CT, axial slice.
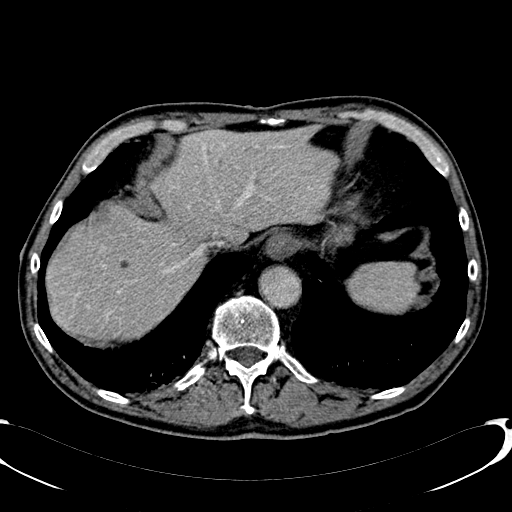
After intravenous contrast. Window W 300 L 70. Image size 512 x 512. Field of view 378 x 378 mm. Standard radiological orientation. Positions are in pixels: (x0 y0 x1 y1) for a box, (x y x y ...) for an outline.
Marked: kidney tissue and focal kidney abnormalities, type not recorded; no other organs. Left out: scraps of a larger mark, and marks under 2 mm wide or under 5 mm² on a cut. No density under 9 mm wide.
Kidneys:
The slice lies above the level of the kidneys, by about 4 cm; no kidney tissue is cut.